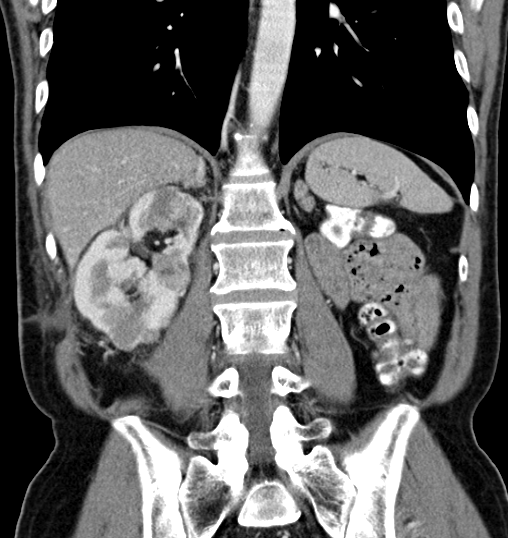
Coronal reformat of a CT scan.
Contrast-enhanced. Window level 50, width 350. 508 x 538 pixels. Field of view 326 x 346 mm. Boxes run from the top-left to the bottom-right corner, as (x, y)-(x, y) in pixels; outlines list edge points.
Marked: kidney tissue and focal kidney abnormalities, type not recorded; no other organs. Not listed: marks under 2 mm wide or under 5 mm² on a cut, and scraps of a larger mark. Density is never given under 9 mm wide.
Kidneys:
Right kidney tissue: outline (171, 188) (179, 189) (189, 194) (201, 205) (204, 211) (204, 217) (200, 223) (199, 236) (191, 249) (188, 257) (189, 268) (185, 268) (186, 264) (182, 262) (181, 259) (174, 255) (172, 252) (169, 252) (165, 254) (162, 252) (173, 242) (176, 233) (174, 230) (149, 231) (142, 237) (141, 241) (134, 244) (130, 248) (129, 251) (132, 255) (141, 259) (149, 271) (159, 277) (170, 288) (175, 290) (183, 288) (183, 291) (174, 300) (173, 310) (160, 331) (147, 329) (144, 327) (145, 322) (141, 319) (142, 313) (144, 312) (143, 311) (130, 308) (121, 308) (115, 309) (111, 313) (104, 316) (104, 317) (107, 320) (107, 323) (109, 325) (114, 325) (111, 330) (113, 336) (109, 336) (87, 318) (79, 310) (77, 306) (74, 298) (73, 287) (79, 264) (87, 250) (104, 230) (124, 227) (130, 222) (131, 210) (135, 203) (144, 194) (154, 190) (159, 190) (156, 196) (156, 198) (160, 201) (165, 201) (175, 195) (175, 194) (170, 191). The left renal fossa holds no kidney.
- The right kidney has a focal lesion of 37 mm, at (103, 307)-(159, 349); mean about 70 HU, hypodense to the adjacent parenchyma (135 HU).
- 29 mm focal lesion of the right kidney, medial interpolar region, at (151, 250)-(191, 291); average density 80 HU, lower than the kidney tissue beside it (about 140 HU).
- 13 mm focal lesion of the right kidney, upper pole, at (154, 189)-(177, 206); attenuation near 45 HU, hypodense to the adjacent parenchyma (85 HU).